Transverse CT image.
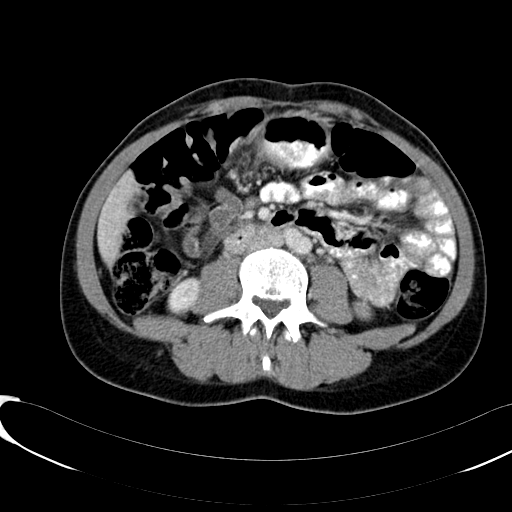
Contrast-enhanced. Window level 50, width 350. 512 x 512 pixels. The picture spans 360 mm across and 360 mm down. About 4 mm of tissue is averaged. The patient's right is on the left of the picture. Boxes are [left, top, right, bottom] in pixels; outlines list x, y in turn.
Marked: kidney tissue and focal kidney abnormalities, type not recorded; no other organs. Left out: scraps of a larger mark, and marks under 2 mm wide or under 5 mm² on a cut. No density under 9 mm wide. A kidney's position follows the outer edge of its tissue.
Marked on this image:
Right kidney tissue: outline [189, 277, 195, 277, 201, 284, 199, 285, 199, 299, 197, 301, 196, 305, 188, 311, 186, 311, 185, 313, 175, 313, 174, 311, 169, 309, 169, 296, 171, 295, 172, 289, 174, 288, 176, 284, 181, 282, 182, 280, 188, 279], cut through its lower pole. Left kidney tissue: outline [356, 302, 367, 303, 371, 307, 371, 312, 373, 313, 371, 315, 370, 319, 360, 319, 359, 317, 354, 316, 353, 307, 354, 303], cut through its lower pole.
No focal abnormality is marked in either kidney on this image.